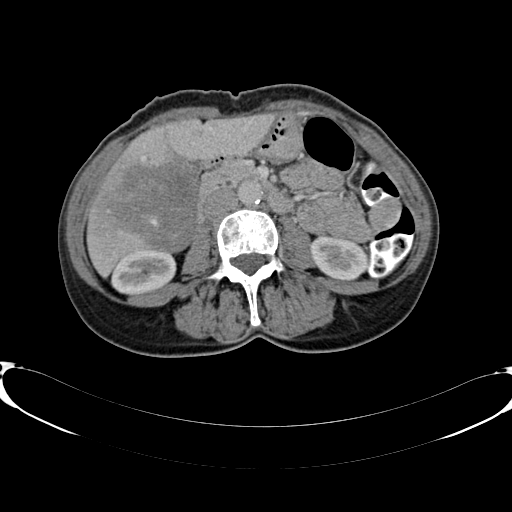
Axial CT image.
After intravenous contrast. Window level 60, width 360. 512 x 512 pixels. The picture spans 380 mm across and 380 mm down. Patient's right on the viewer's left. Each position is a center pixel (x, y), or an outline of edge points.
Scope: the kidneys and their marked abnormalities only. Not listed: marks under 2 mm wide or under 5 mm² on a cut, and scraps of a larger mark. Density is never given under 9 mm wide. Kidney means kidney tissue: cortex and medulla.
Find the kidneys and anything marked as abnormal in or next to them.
Right kidney tissue: outline (138, 251) (163, 251) (170, 253) (172, 258) (175, 260) (175, 266) (177, 267) (175, 269) (175, 274) (166, 286) (157, 288) (156, 290) (144, 292) (143, 294) (137, 295) (121, 294) (112, 286) (113, 271) (115, 270) (116, 265) (120, 262) (120, 260) (123, 257) (131, 255) (132, 253), cut through its lower pole. Left kidney tissue: outline (321, 236) (340, 238) (341, 240) (350, 241) (351, 243) (358, 245) (366, 253) (366, 256) (368, 257) (368, 264) (366, 265) (366, 271) (364, 274) (360, 278) (354, 280) (353, 282) (349, 282) (348, 280) (338, 280) (329, 278) (328, 276) (323, 274) (315, 264) (313, 259) (313, 252) (311, 251) (311, 248) (313, 247) (313, 241); the slice crosses its lower pole.
No focal abnormality is recorded in either kidney on this cut.